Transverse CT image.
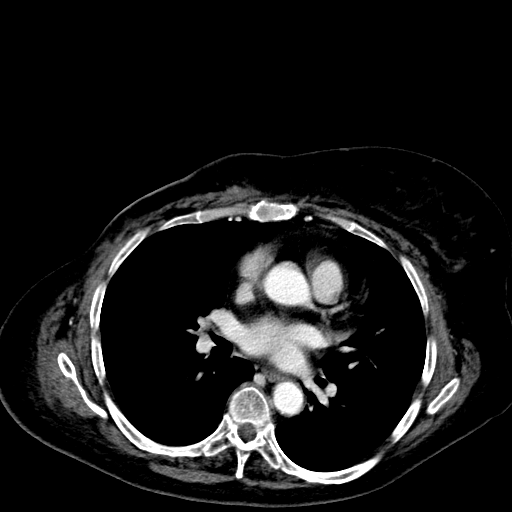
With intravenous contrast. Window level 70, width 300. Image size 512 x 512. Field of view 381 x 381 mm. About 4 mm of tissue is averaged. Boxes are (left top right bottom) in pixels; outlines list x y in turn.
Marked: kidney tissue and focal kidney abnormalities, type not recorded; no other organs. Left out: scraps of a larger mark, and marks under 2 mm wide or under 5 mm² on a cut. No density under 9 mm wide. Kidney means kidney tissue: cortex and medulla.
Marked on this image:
The slice lies above the level of the kidneys, by about 10 cm; no kidney tissue is cut.